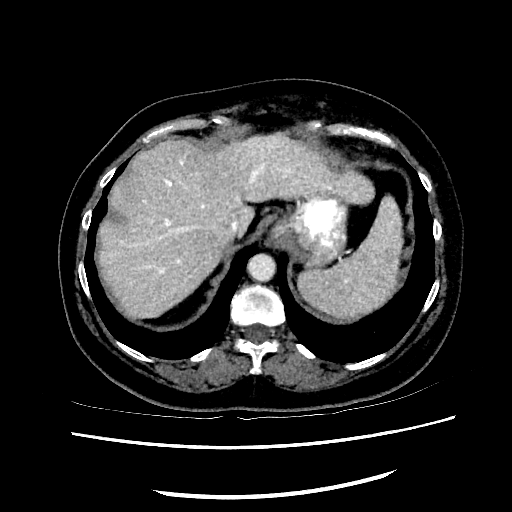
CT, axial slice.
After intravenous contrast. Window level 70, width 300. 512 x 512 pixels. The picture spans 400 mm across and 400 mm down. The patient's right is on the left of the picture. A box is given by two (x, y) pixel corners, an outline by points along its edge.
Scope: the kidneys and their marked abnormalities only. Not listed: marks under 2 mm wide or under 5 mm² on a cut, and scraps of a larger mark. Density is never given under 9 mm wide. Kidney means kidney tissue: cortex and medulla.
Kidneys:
The slice lies above the level of the kidneys, by less than 3 cm; no kidney tissue is cut.